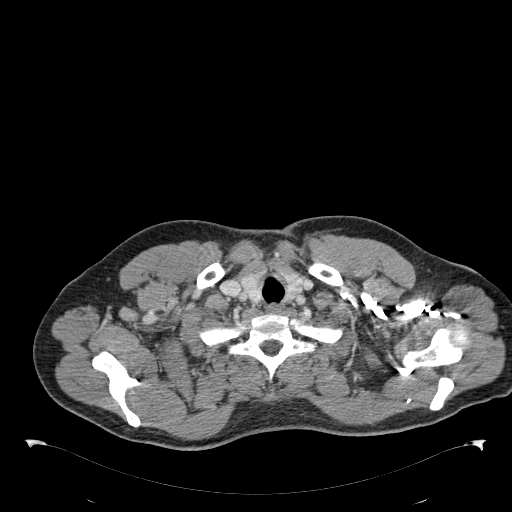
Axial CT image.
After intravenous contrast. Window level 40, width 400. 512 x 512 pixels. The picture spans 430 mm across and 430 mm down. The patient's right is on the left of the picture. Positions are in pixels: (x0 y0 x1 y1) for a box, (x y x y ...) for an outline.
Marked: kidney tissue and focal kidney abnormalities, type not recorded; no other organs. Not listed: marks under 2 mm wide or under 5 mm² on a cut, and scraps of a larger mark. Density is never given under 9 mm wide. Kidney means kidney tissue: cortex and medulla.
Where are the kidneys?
No kidney is on this slice, which lies roughly 27 cm above the level of the kidneys.
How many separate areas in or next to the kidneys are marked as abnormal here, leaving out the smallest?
None.